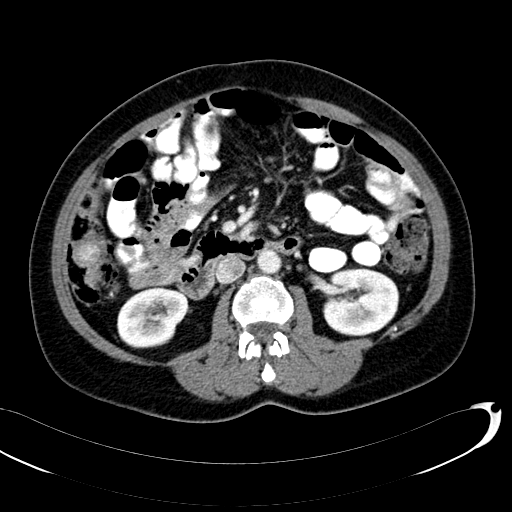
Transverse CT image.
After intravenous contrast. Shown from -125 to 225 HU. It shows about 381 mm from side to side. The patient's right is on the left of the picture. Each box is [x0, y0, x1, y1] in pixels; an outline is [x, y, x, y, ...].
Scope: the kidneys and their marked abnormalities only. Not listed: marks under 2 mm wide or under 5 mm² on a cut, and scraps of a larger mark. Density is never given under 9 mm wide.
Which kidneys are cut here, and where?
Right kidney tissue: outline [151, 288, 163, 288, 183, 294, 188, 304, 187, 313, 176, 325, 173, 335, 165, 343, 160, 345, 152, 345, 151, 347, 134, 347, 133, 345, 130, 345, 122, 340, 120, 330, 118, 329, 118, 316, 120, 315, 121, 309, 124, 307, 124, 305, 130, 298, 136, 296, 141, 291]. Left kidney tissue: outline [347, 269, 370, 269, 378, 271, 379, 273, 386, 275, 394, 282, 398, 290, 399, 303, 394, 317, 379, 331, 369, 333, 368, 335, 363, 336, 347, 335, 346, 333, 336, 331, 328, 324, 324, 313, 324, 306, 328, 301, 335, 300, 338, 302, 355, 302, 361, 296, 367, 293, 366, 290, 349, 289, 351, 288, 332, 283, 332, 278, 336, 272, 346, 271]; the slice crosses its mid portion.
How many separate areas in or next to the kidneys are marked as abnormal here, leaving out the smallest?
None.
No focal abnormality is marked in either kidney on this image.